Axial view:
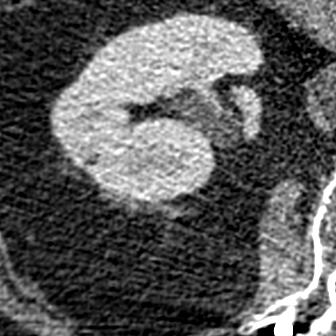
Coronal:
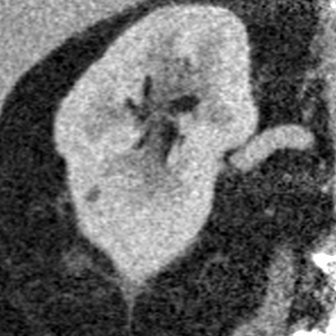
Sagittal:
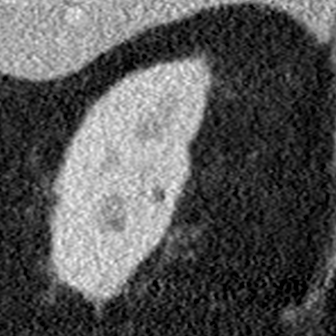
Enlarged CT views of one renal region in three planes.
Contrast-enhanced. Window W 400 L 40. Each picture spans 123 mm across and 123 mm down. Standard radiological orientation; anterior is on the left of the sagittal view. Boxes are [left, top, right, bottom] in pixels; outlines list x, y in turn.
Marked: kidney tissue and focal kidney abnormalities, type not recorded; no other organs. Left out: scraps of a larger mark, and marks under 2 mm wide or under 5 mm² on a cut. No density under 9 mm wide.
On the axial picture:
Right kidney tissue: outline [182, 15, 202, 15, 204, 17, 210, 17, 221, 22, 225, 22, 239, 29, 253, 43, 260, 54, 260, 67, 257, 74, 228, 74, 226, 76, 216, 76, 211, 80, 214, 83, 210, 83, 208, 85, 196, 85, 191, 88, 182, 88, 174, 92, 169, 92, 164, 97, 155, 97, 145, 104, 134, 102, 131, 107, 131, 116, 141, 124, 157, 117, 168, 117, 176, 122, 189, 124, 193, 128, 205, 131, 208, 134, 212, 145, 212, 165, 210, 167, 208, 178, 203, 183, 200, 183, 185, 192, 172, 194, 168, 199, 126, 199, 127, 195, 113, 192, 107, 188, 101, 187, 81, 171, 65, 146, 58, 141, 58, 135, 54, 131, 51, 117, 56, 109, 58, 100, 78, 78, 88, 61, 108, 43, 115, 38, 132, 33, 138, 29, 159, 24, 167, 20, 172, 20]; the slice crosses its middle third.
- The right kidney has a focal abnormality of 7 by 5 mm, posterolateral part, at [81, 152, 103, 169].
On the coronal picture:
Right kidney tissue: outline [174, 4, 196, 4, 216, 7, 231, 13, 243, 26, 246, 31, 248, 53, 252, 66, 254, 103, 257, 124, 247, 135, 246, 142, 235, 145, 226, 153, 215, 182, 207, 219, 204, 223, 199, 239, 193, 248, 177, 265, 161, 272, 136, 278, 127, 273, 113, 260, 88, 233, 83, 227, 82, 222, 79, 220, 76, 212, 69, 172, 64, 159, 58, 150, 54, 134, 56, 120, 65, 99, 90, 66, 98, 62, 132, 26, 149, 14].
The right kidney has a focal abnormality of 6 by 5 mm, lateral part, at [82, 187, 103, 203].
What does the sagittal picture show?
Right kidney tissue: outline [181, 61, 199, 61, 203, 63, 205, 65, 206, 80, 203, 101, 203, 117, 199, 122, 195, 135, 191, 170, 184, 186, 175, 216, 167, 224, 167, 228, 158, 241, 123, 286, 117, 289, 93, 291, 78, 284, 65, 272, 60, 266, 58, 257, 54, 251, 52, 226, 54, 221, 54, 208, 56, 205, 56, 191, 60, 181, 61, 170, 83, 125, 102, 101, 121, 82, 132, 74, 150, 65].
- Focal abnormality of the right kidney, 7 by 6 mm, at [105, 212, 126, 233].
- Focal abnormality of the right kidney, posterior middle third, 5 by 5 mm, at [151, 187, 168, 204].
Axial [81, 152, 103, 169], coronal [82, 187, 103, 203] and sagittal [151, 187, 168, 204] show the same focal abnormality: right kidney, posterolateral middle third, transverse 7 mm, AP 5 mm, craniocaudal 5 mm.